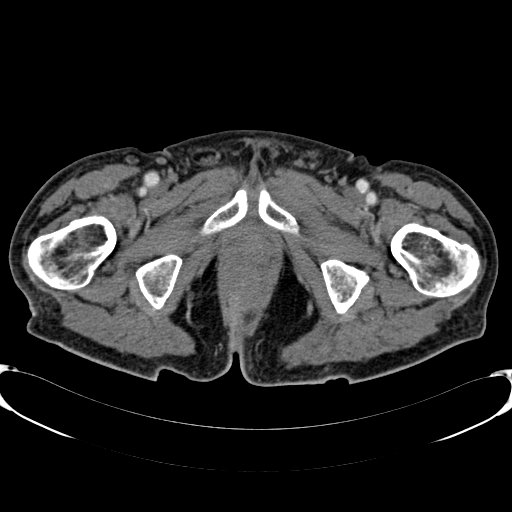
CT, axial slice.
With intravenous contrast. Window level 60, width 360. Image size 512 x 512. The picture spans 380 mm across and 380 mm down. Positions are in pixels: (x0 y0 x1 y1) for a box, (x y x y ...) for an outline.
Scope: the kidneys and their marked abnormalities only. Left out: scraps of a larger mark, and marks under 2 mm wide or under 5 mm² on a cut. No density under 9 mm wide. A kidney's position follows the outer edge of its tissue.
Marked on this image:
This slice is roughly 24 cm below the level of the kidneys and shows no kidney.